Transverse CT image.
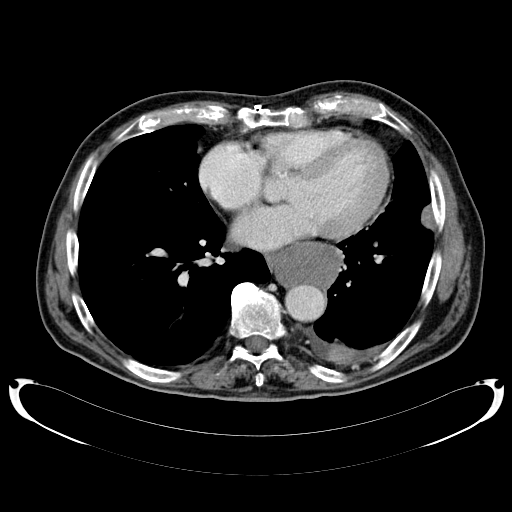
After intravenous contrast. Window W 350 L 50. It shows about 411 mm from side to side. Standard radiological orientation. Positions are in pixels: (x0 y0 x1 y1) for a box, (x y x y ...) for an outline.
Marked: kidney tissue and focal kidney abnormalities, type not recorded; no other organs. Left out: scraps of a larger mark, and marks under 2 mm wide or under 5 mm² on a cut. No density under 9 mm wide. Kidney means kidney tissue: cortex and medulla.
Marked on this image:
This slice is about 9 cm above the level of the kidneys and shows no kidney.